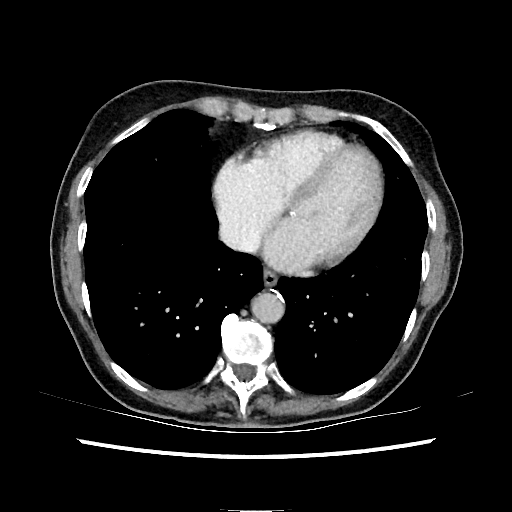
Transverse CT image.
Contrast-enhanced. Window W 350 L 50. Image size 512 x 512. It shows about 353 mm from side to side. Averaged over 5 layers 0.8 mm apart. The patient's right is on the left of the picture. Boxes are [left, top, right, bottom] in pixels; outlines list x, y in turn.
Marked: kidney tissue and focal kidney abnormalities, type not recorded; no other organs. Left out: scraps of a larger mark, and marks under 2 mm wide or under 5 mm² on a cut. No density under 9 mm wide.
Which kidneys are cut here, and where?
No kidney is on this slice, which lies roughly 7 cm above the level of the kidneys.
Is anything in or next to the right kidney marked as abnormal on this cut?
No.
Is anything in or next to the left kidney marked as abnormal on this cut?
No.